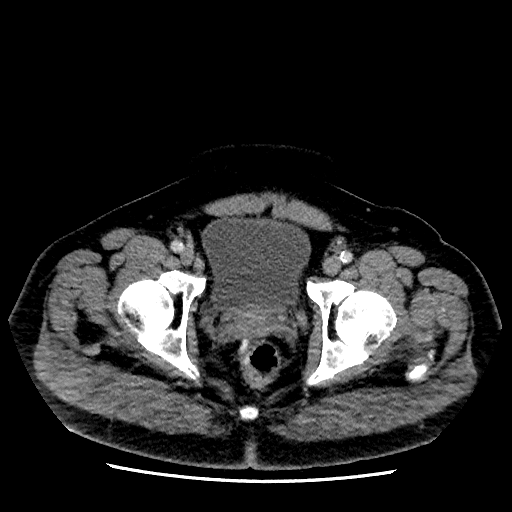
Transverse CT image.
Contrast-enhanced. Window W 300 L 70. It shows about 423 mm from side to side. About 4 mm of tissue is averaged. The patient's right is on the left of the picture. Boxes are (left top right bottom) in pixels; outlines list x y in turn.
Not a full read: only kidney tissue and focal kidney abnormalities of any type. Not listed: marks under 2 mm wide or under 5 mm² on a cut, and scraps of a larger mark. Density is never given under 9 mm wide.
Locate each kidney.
This slice is roughly 14 cm below the level of the kidneys and shows no kidney.
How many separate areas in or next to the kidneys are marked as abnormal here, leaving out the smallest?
None.